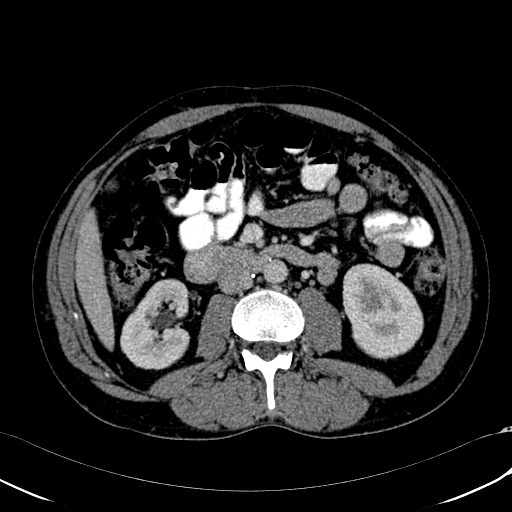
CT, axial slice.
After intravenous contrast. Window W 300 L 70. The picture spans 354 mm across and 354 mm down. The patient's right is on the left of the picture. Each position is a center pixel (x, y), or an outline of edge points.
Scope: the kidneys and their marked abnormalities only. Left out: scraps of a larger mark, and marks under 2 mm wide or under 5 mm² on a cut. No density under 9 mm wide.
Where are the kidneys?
Right kidney tissue: outline (162, 280) (175, 280) (183, 284) (188, 293) (188, 310) (186, 314) (179, 315) (178, 309) (174, 306) (175, 301) (173, 299) (163, 300) (158, 303) (156, 310) (152, 315) (148, 312) (146, 314) (145, 318) (149, 320) (148, 328) (151, 333) (157, 335) (160, 341) (163, 339) (163, 334) (165, 330) (185, 330) (189, 335) (189, 343) (182, 355) (170, 366) (159, 369) (148, 369) (139, 367) (140, 366) (136, 364) (125, 353) (120, 346) (120, 337) (127, 319) (138, 308) (138, 306) (155, 284). Left kidney tissue: outline (360, 264) (371, 264) (377, 266) (394, 276) (412, 294) (419, 307) (422, 316) (422, 330) (418, 339) (412, 347) (399, 355) (385, 358) (373, 357) (360, 347) (353, 338) (353, 326) (345, 310) (343, 301) (343, 284) (345, 281) (345, 276) (351, 268) (354, 267) (352, 266) (357, 266); the slice crosses its lower pole.
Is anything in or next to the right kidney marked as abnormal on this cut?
Yes. The right kidney has a focal abnormality of 6 x 5 mm, anterolateral part, at center (149, 316).
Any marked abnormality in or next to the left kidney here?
No. The left kidney shows no marked focal abnormality here.